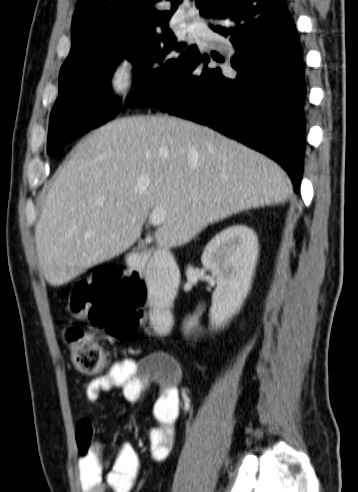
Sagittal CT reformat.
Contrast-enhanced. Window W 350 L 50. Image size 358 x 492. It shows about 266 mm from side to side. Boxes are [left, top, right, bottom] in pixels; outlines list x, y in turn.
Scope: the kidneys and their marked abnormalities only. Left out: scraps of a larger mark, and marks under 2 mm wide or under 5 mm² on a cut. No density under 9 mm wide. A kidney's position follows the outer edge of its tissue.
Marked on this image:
Right kidney tissue: in two parts, [182, 315, 199, 336] and outline [231, 224, 246, 224, 251, 228, 257, 239, 258, 256, 251, 279, 250, 288, 242, 304, 235, 314, 222, 328, 213, 328, 211, 325, 210, 315, 213, 303, 213, 293, 215, 291, 216, 286, 212, 284, 211, 274, 204, 268, 201, 258, 204, 249, 209, 241, 219, 232, 221, 232].
No abnormality is recorded in the right kidney on this cut.